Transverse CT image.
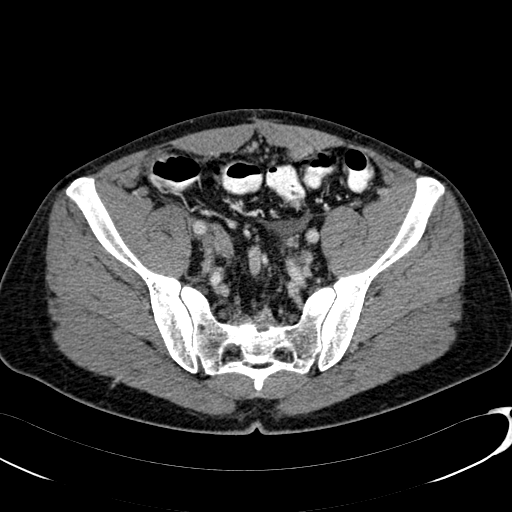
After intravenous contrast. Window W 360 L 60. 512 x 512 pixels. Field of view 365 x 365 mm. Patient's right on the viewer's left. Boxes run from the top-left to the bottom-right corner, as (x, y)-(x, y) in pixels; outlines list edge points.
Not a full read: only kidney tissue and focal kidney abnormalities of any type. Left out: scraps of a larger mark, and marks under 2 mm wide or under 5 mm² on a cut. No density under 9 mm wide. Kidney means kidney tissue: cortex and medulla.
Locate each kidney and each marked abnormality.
This slice is roughly 12 cm below the level of the kidneys and shows no kidney.